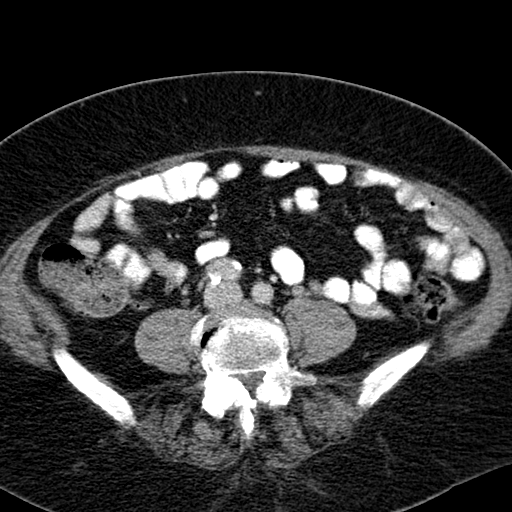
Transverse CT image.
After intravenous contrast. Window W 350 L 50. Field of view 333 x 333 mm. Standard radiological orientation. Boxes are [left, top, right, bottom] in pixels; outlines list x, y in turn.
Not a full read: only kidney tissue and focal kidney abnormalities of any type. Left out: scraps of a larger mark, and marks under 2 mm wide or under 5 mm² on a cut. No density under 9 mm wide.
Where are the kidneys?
No kidney is on this slice, which lies roughly 3 cm below the level of the kidneys.
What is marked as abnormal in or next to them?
None.